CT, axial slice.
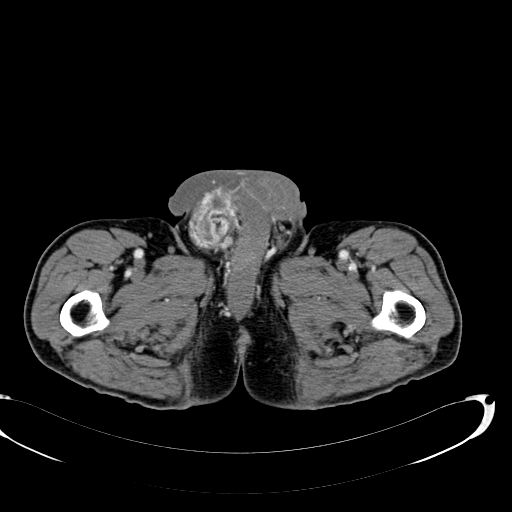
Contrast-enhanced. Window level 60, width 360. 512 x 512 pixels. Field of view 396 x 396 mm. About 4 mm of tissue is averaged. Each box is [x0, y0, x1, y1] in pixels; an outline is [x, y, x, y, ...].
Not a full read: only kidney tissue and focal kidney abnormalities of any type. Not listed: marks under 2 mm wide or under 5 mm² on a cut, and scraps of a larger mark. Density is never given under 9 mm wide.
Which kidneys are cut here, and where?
No kidney is on this slice, which lies roughly 24 cm below the level of the kidney.
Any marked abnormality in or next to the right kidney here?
No.
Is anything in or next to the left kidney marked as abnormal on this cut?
No.